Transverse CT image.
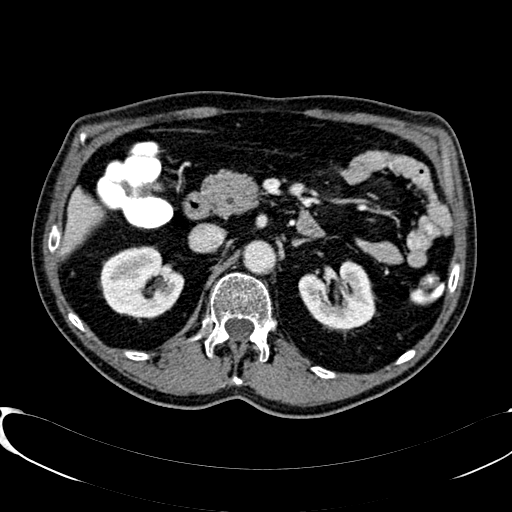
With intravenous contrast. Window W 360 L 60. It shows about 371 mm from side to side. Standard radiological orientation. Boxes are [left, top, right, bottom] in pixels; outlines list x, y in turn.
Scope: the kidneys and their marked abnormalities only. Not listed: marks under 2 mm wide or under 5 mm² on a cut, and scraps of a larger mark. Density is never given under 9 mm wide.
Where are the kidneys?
Right kidney [100, 245, 186, 319]. The left renal parenchyma is at [297, 260, 377, 332].
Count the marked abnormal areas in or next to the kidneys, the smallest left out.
None.
No focal abnormality is marked in either kidney on this image.